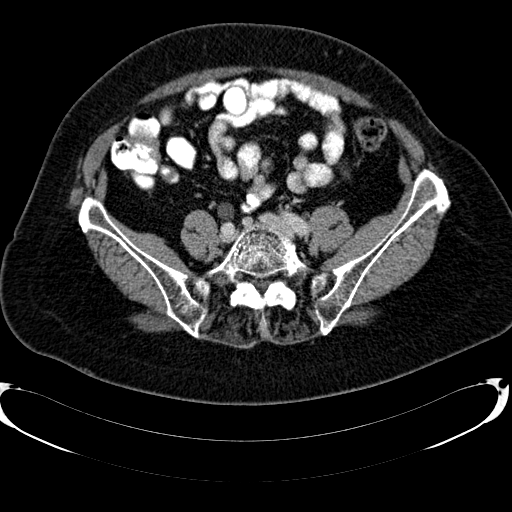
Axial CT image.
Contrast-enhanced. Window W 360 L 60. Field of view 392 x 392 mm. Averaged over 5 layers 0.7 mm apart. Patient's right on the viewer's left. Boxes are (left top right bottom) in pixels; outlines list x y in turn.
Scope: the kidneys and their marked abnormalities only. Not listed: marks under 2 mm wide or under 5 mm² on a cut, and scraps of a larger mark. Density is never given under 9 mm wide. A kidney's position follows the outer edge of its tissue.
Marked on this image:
This slice is roughly 5 cm below the level of the kidneys and shows no kidney.